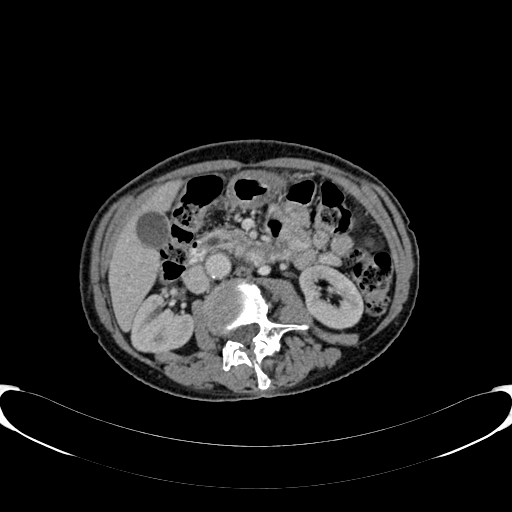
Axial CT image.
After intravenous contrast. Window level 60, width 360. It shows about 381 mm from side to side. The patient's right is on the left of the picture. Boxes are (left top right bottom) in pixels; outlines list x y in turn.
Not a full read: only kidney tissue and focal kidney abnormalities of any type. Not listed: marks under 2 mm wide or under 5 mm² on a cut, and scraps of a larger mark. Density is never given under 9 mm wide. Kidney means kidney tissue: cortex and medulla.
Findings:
Right kidney tissue: outline (154 295 162 297 164 300 164 303 157 308 157 310 159 312 162 312 170 309 175 315 180 316 182 314 188 314 194 319 194 332 189 340 179 348 166 352 145 353 138 351 133 346 131 334 134 318 138 309 147 299), cut through its middle third. Left kidney tissue: outline (316 266 330 267 340 272 356 286 364 302 363 315 358 323 345 329 330 328 314 318 308 311 305 297 300 285 300 276 302 272 307 268).
No focal abnormality is marked in either kidney on this image.